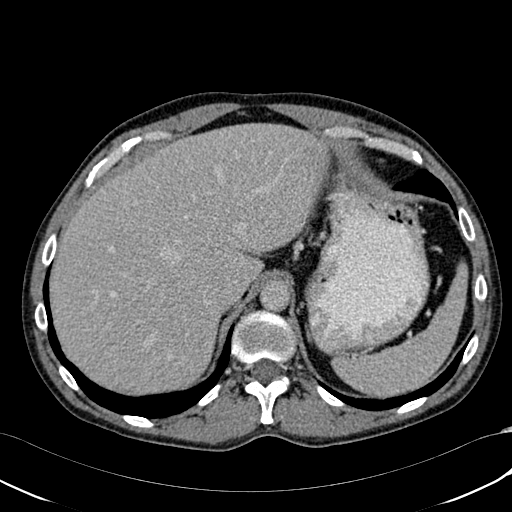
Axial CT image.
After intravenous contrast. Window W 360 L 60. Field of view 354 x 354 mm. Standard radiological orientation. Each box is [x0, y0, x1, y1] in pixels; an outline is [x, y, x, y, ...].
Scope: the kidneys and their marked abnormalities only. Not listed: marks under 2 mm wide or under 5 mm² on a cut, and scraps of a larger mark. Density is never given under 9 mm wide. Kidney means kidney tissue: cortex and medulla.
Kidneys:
No kidney is on this slice, which lies less than 3 cm above the level of the kidneys.